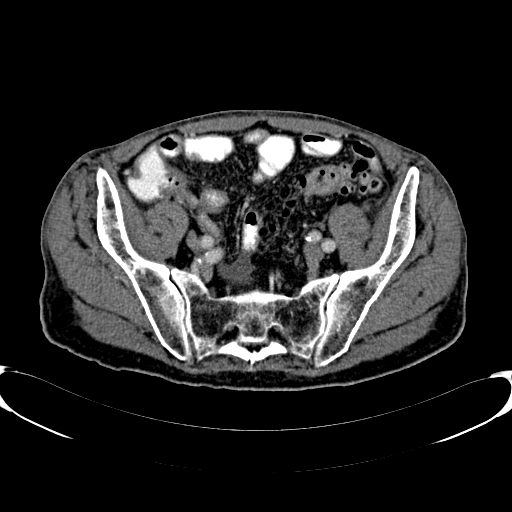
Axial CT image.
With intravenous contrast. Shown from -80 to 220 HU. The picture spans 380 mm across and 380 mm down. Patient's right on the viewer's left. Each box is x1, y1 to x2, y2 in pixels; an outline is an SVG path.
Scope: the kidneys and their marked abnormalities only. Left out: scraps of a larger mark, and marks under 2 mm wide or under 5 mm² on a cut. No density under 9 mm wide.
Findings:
This slice is about 12 cm below the level of the kidneys and shows no kidney.